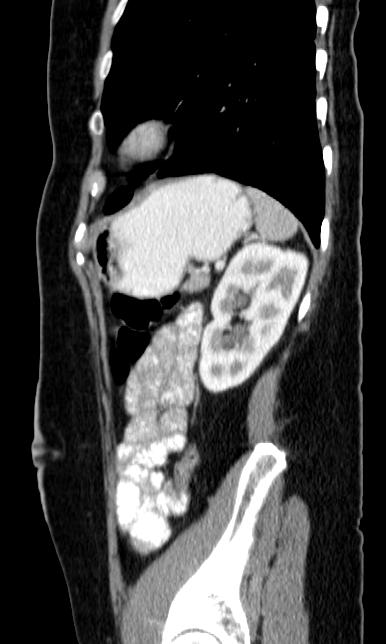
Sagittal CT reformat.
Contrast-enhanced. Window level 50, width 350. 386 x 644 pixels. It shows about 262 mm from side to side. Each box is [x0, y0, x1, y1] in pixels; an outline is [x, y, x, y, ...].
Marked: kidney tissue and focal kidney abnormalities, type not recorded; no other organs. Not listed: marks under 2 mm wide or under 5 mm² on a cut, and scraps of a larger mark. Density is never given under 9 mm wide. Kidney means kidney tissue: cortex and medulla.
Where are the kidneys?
The left renal parenchyma is at [197, 242, 310, 394].
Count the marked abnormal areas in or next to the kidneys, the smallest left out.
None.
The left kidney shows no marked focal lesion here.